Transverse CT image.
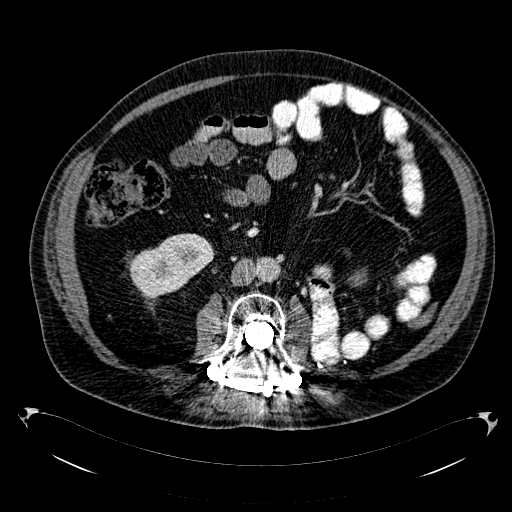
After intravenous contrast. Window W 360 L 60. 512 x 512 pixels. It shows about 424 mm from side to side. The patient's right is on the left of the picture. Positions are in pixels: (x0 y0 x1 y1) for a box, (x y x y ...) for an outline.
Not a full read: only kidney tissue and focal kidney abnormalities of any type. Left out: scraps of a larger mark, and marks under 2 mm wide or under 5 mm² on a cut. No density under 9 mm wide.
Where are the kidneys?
Right kidney (131 232 215 298), at the level of its lower third. The left kidney is not seen on this cut.
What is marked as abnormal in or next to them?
None to list on this cut.